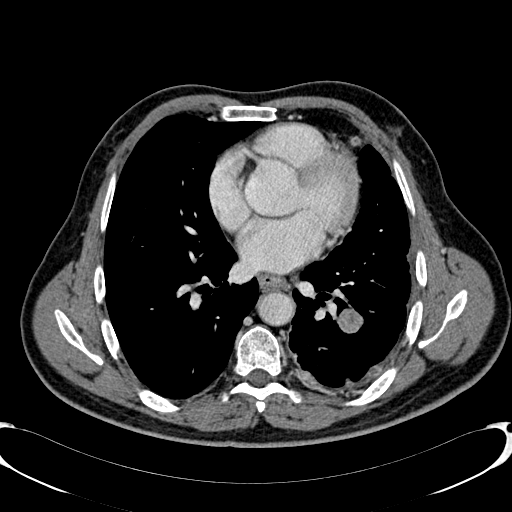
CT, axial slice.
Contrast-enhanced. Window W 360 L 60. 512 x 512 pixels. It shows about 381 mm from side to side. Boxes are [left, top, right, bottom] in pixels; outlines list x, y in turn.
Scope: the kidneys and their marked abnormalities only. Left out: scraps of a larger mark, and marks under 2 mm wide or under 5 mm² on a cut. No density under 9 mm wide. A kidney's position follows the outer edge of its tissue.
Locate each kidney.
This slice is roughly 13 cm above the level of the kidneys and shows no kidney.
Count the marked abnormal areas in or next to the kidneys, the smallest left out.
None.